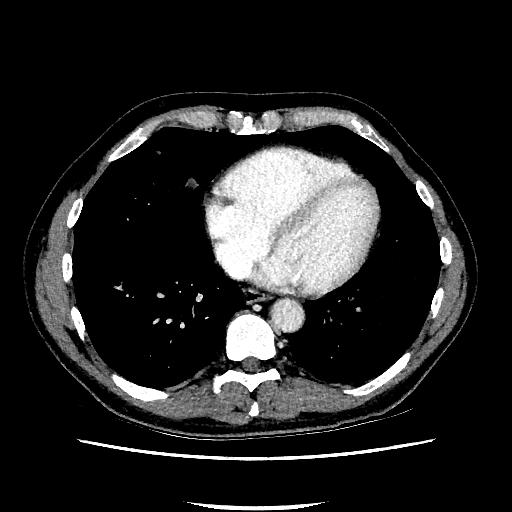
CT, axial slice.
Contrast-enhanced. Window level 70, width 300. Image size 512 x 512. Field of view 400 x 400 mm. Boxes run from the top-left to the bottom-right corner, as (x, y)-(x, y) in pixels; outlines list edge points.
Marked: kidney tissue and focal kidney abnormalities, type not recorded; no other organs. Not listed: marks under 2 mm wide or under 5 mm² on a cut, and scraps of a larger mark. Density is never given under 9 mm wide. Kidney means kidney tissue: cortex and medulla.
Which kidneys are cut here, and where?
The slice lies above the level of the kidneys, by about 8 cm; no kidney tissue is cut.
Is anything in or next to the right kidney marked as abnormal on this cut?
No.
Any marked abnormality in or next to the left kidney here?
No.